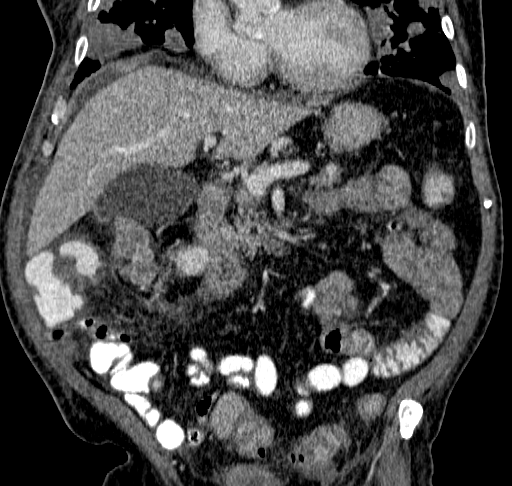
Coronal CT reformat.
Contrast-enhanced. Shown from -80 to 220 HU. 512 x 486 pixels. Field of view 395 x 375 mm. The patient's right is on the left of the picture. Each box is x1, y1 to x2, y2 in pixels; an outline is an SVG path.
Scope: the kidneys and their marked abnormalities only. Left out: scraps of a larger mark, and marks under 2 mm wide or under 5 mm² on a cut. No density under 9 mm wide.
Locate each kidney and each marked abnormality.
Right kidney tissue: outline M185 243H196L207 249L209 257V266L202 271H199V266L203 263H202H199L197 261H185L183 263H179L178 262V253L182 249V247Z. No left kidney on this image.
Focal abnormality of the right kidney, 52 by 36 mm, outline M123 220H136L138 222H141L142 226L150 232V240L152 244L147 247V248L150 251V256L147 258L148 261L155 264L159 269L157 274L154 276V280L141 286H133L126 276L119 274L117 272L119 268H126L127 264L133 261L130 259H121L119 257H116L111 250L113 240L117 238L114 236V233L118 229L115 227L117 222H121Z; about 60 HU inside. Focal abnormality of the right kidney, 22 by 10 mm, at x1=174 y1=259 x2=205 y2=275; mean about 125 HU, similar to the adjacent parenchyma (115 HU).
Summary: two separate marked areas, the largest 52 by 36 mm on the right.